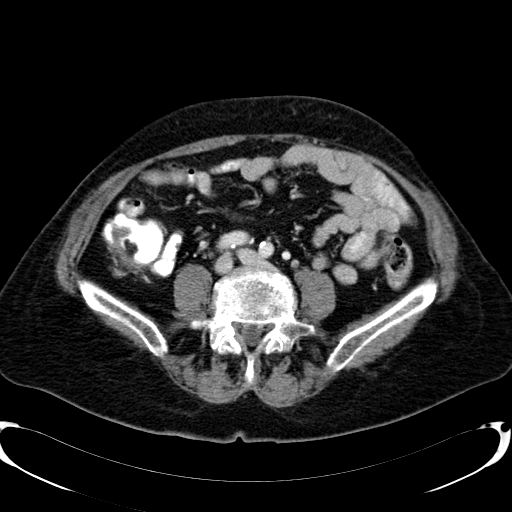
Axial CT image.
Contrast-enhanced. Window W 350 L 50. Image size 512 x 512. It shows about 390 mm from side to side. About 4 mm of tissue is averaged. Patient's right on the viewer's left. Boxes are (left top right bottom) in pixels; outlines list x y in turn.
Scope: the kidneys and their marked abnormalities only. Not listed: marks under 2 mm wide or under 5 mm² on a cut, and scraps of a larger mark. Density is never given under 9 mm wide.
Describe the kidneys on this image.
The slice lies below the level of the kidney, by about 3 cm; no kidney tissue is cut.